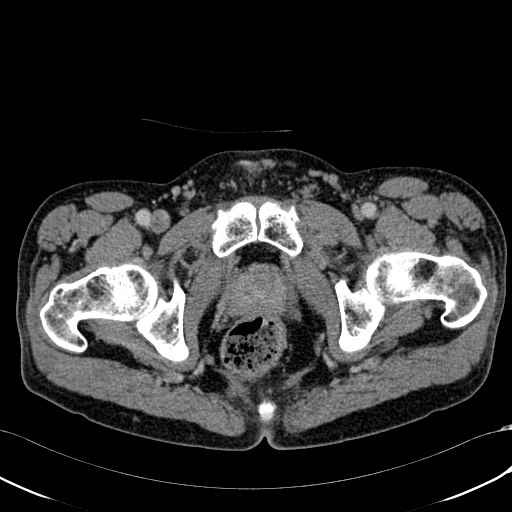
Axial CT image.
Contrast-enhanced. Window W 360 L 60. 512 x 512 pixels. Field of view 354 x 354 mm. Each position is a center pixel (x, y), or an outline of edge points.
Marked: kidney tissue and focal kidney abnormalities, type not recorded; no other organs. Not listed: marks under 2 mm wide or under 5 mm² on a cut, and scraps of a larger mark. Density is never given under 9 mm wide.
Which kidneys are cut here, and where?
No kidney is on this slice, which lies roughly 19 cm below the level of the kidneys.
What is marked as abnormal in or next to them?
None.